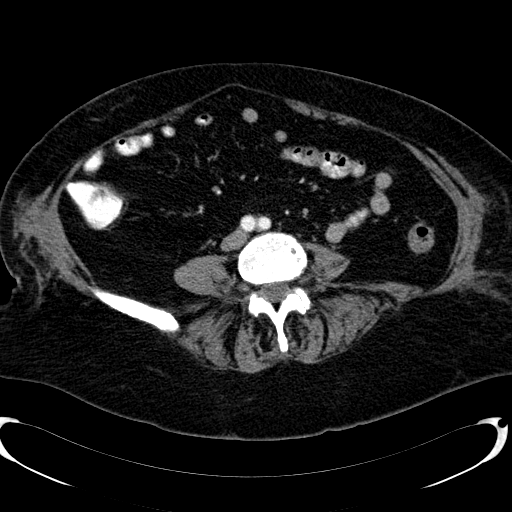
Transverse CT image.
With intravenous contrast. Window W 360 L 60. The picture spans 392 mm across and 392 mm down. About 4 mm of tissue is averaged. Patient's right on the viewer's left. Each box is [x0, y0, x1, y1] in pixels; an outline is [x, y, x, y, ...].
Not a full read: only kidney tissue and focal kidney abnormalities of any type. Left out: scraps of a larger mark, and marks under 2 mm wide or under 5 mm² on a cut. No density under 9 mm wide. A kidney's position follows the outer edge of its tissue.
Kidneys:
No kidney is on this slice, which lies about 3 cm below the level of the kidneys.